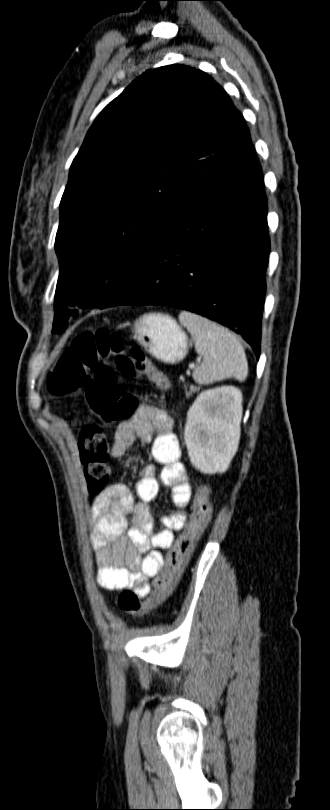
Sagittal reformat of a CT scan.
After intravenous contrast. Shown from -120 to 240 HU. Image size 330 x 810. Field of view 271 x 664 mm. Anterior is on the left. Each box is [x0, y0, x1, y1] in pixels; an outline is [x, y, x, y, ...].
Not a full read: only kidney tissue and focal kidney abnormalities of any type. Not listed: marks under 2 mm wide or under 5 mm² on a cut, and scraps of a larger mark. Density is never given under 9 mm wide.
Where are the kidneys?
Left kidney tissue: [182, 384, 244, 476].
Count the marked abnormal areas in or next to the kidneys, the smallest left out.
None.
No focal abnormality is marked in the left kidney on this image.